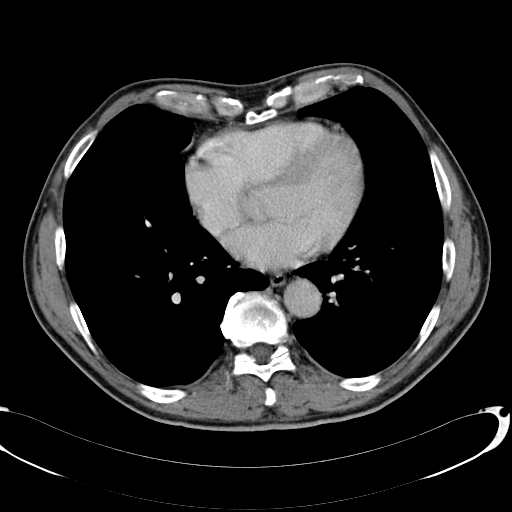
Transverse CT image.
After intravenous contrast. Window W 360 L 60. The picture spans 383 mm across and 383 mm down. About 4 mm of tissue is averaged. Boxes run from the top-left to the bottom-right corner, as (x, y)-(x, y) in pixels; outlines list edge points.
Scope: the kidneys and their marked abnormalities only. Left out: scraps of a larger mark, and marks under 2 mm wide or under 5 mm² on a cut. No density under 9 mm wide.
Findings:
This slice is about 10 cm above the level of the kidneys and shows no kidney.